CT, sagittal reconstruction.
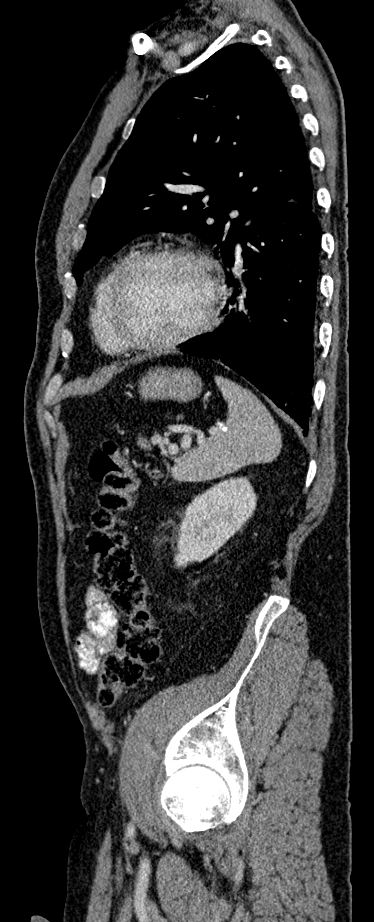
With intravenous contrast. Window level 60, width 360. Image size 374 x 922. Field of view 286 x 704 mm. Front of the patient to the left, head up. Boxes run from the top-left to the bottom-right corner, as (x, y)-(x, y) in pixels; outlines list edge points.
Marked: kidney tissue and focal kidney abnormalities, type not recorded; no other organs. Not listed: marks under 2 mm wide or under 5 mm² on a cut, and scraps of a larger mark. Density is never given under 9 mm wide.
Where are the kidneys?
The left renal parenchyma is at (173, 475)-(260, 570).
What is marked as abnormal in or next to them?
No focal abnormality is marked in the left kidney on this image.